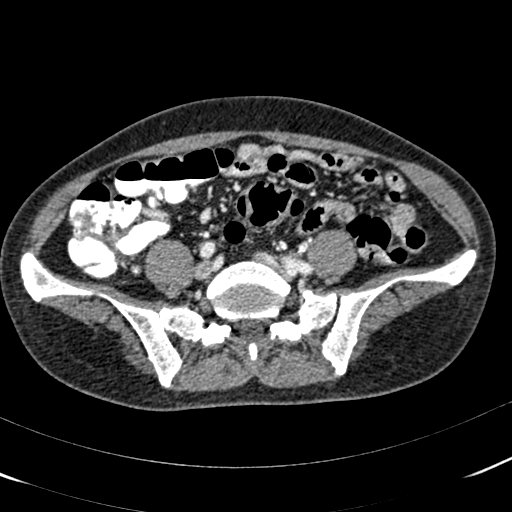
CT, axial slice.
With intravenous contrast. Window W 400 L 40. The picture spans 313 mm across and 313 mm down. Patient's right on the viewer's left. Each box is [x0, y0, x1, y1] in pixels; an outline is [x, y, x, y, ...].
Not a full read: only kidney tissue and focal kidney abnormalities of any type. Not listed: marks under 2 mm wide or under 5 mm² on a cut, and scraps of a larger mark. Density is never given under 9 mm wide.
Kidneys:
No kidney is on this slice, which lies about 6 cm below the level of the kidneys.